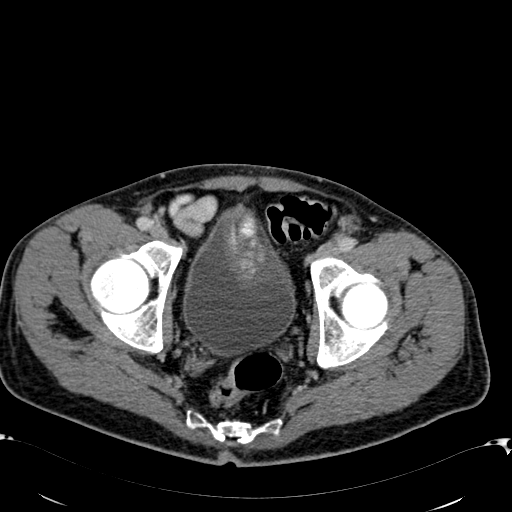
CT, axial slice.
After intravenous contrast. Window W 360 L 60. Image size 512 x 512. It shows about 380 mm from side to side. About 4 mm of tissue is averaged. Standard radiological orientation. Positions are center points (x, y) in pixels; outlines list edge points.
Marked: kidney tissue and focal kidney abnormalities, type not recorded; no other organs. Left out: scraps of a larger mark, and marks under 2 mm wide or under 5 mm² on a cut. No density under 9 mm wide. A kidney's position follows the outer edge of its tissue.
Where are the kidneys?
No kidney is on this slice, which lies about 8 cm below the level of the kidneys.
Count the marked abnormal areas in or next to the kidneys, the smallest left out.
None.